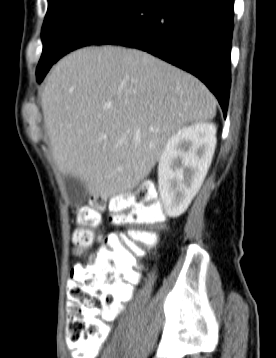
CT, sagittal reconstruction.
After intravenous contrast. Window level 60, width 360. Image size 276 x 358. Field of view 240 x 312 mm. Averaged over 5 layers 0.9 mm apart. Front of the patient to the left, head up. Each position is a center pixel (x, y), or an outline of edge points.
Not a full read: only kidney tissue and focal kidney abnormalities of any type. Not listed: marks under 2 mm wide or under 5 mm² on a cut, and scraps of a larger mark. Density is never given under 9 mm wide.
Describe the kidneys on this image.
Right kidney tissue: outline (199, 122) (209, 122) (217, 127) (217, 146) (214, 151) (213, 160) (203, 180) (198, 194) (194, 198) (186, 212) (177, 219) (169, 218) (166, 217) (164, 213) (158, 189) (158, 165) (160, 154) (168, 141) (179, 129) (184, 126) (188, 126).